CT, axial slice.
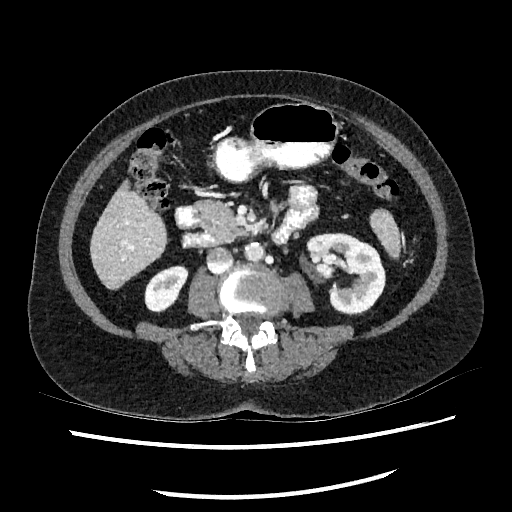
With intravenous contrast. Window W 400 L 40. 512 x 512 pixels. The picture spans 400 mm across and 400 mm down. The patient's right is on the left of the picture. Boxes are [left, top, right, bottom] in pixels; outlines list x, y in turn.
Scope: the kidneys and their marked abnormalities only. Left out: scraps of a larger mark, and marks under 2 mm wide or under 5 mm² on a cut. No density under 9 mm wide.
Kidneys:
The right renal parenchyma is at [144, 264, 190, 313], at the level of its lower pole. Left kidney [307, 232, 388, 316], at the level of its interpolar region.
No focal abnormality is marked in either kidney on this image.